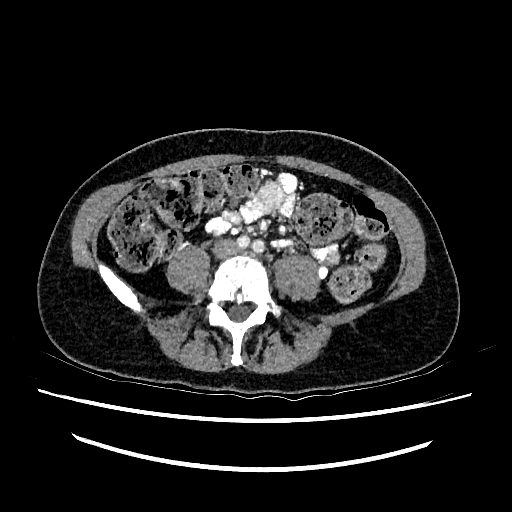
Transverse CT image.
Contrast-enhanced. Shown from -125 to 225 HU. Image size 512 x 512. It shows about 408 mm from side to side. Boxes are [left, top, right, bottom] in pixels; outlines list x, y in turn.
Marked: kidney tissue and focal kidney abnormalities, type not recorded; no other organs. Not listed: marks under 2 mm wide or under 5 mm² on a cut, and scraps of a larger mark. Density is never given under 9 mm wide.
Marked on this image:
The slice lies below the level of the kidneys, by roughly 3 cm; no kidney tissue is cut.